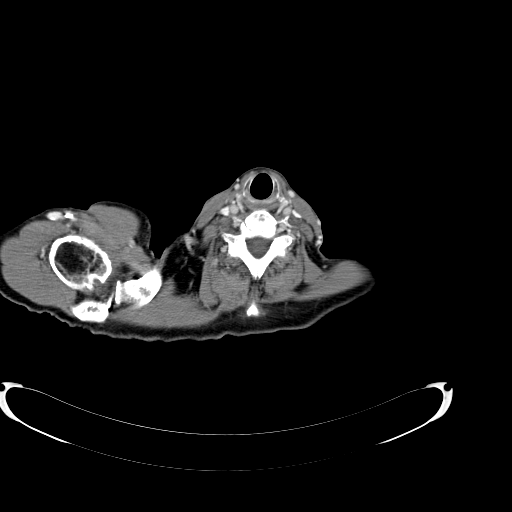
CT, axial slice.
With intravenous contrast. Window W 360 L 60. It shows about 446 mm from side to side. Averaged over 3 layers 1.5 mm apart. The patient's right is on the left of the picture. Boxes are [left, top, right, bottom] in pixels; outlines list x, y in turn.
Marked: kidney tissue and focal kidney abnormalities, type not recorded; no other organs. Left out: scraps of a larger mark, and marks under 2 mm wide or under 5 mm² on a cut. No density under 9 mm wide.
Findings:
The slice lies above the level of the kidneys, by about 32 cm; no kidney tissue is cut.